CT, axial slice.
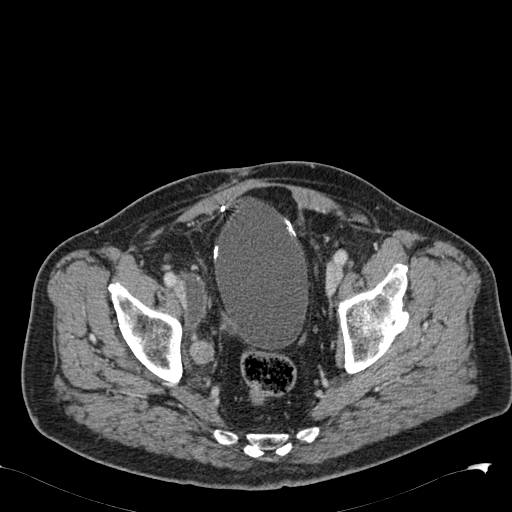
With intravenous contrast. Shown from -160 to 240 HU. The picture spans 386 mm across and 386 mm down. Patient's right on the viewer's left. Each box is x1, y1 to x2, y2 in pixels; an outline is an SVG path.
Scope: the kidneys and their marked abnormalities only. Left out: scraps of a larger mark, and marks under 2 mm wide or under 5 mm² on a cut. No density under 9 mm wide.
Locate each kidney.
This slice is roughly 11 cm below the level of the kidney and shows no kidney.
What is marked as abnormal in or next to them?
None.